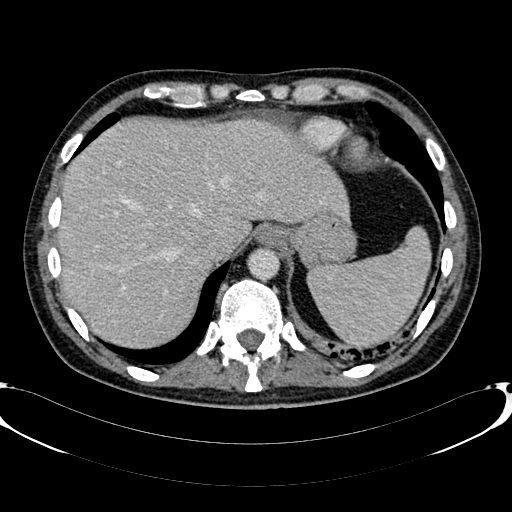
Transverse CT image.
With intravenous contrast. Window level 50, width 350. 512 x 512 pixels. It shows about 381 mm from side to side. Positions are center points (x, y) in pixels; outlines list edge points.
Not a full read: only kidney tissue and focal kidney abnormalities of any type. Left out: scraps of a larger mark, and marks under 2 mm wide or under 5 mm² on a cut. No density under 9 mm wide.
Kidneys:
This slice is less than 3 cm above the level of the kidneys and shows no kidney.